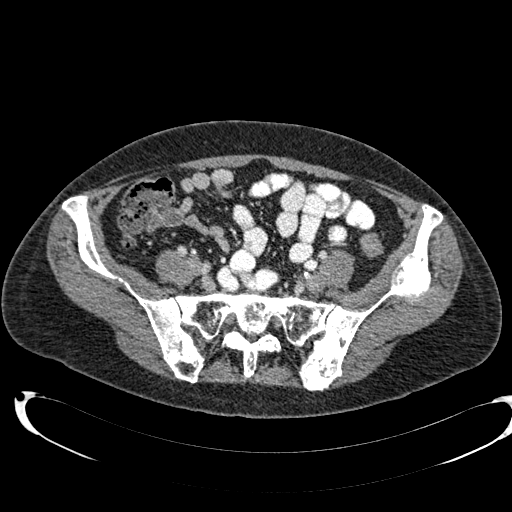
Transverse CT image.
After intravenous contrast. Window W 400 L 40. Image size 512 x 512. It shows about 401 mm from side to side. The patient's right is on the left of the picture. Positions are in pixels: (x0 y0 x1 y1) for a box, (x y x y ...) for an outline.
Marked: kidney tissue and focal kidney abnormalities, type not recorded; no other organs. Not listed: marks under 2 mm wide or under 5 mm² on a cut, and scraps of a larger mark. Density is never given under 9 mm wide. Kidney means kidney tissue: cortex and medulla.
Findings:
No kidney is on this slice, which lies roughly 4 cm below the level of the kidneys.